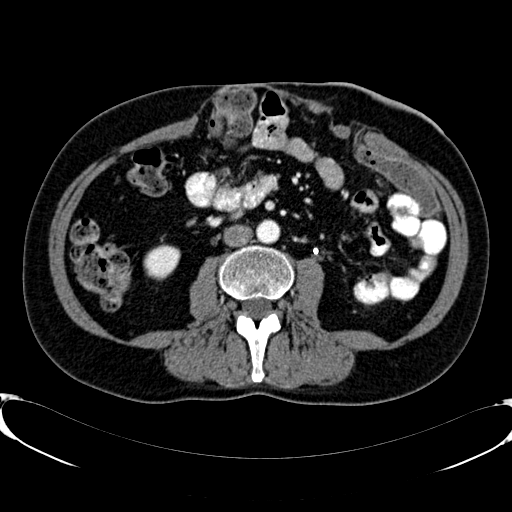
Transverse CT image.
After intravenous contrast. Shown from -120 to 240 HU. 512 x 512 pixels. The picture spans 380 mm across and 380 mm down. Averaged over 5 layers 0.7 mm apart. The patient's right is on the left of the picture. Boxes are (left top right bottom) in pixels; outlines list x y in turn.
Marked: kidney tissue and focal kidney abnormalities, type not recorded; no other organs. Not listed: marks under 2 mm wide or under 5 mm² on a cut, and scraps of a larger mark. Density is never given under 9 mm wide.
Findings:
Right kidney (144 243 183 281); the slice crosses its lower pole. No left kidney on this image.
No focal abnormality is marked in the right kidney on this image.